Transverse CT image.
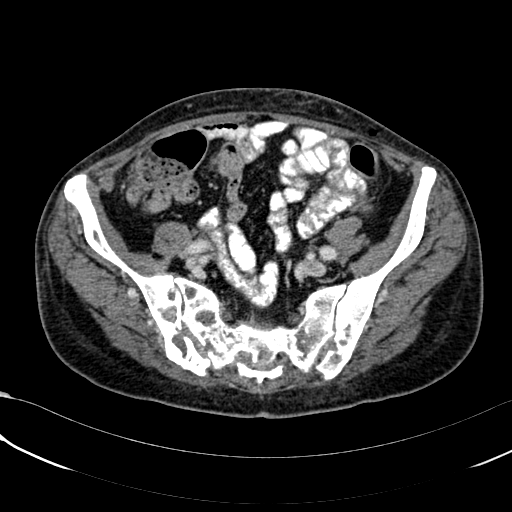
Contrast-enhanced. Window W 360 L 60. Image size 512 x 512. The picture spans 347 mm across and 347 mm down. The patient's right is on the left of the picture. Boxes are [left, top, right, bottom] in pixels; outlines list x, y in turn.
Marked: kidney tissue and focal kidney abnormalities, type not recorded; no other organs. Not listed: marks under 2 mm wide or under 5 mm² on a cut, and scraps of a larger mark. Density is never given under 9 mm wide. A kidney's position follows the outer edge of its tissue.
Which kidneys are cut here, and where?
No kidney is on this slice, which lies roughly 6 cm below the level of the kidneys.
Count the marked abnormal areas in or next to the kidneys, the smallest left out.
None.